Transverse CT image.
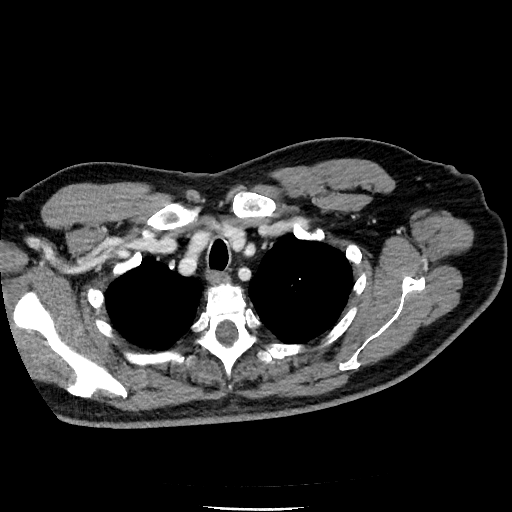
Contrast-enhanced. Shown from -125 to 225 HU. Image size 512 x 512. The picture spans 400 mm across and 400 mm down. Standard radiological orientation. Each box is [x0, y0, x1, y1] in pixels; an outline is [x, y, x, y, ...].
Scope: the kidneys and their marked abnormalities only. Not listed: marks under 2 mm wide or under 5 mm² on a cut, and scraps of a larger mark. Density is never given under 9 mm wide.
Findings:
This slice is roughly 21 cm above the level of the kidney and shows no kidney.